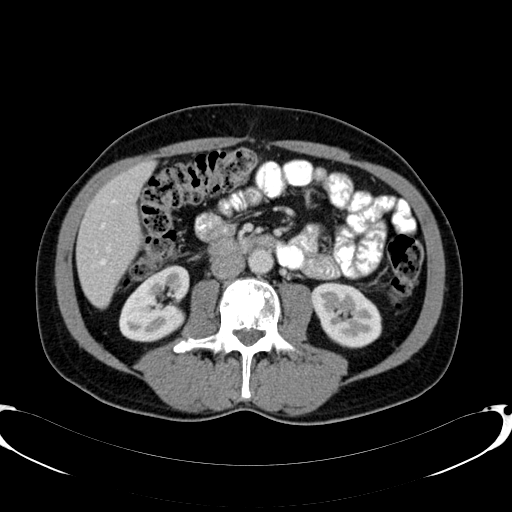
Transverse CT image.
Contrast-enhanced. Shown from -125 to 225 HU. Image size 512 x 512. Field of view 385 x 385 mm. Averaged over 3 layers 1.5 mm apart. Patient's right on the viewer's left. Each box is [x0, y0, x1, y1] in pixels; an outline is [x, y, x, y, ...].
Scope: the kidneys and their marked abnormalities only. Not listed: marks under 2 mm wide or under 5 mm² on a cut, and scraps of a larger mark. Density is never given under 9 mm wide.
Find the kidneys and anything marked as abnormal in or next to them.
Right kidney tissue: [117, 264, 191, 342]. Left kidney [310, 281, 383, 350], cut through its lower pole.
No abnormality is recorded in either kidney on this cut.